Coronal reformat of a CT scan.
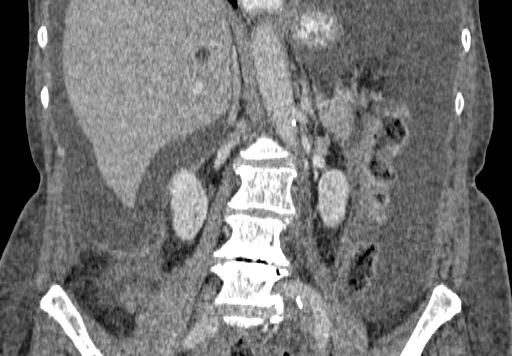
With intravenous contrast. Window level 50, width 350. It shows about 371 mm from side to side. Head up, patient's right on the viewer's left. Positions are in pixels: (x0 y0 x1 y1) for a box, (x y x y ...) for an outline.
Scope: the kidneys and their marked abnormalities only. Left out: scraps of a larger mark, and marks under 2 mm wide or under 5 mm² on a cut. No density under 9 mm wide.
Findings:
The right renal parenchyma is at (168 168 210 244). The left renal parenchyma is at (316 168 350 228).
No focal abnormality is marked in either kidney on this image.